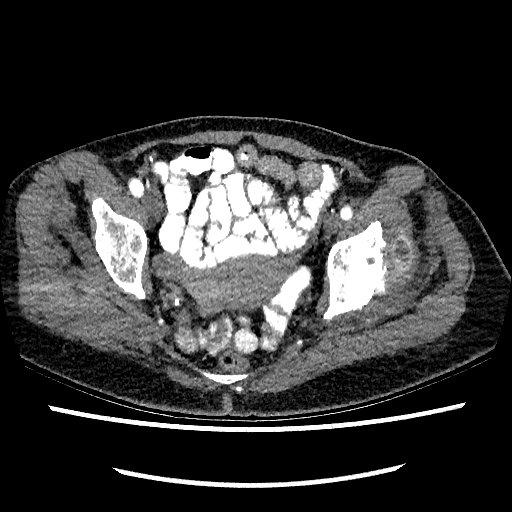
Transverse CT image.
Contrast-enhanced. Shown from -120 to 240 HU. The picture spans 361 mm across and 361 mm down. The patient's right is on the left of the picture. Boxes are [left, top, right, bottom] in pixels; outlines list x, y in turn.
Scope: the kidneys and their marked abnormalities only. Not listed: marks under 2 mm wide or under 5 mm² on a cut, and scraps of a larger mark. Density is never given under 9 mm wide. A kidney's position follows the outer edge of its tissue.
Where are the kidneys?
No kidney is on this slice, which lies about 11 cm below the level of the kidneys.
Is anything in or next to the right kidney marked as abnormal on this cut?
No.
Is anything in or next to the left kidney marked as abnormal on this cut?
No.